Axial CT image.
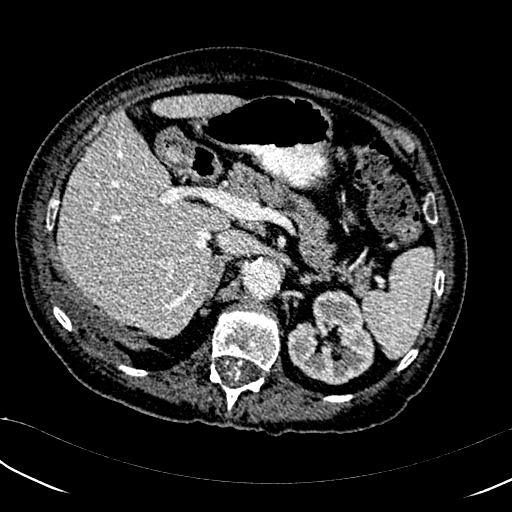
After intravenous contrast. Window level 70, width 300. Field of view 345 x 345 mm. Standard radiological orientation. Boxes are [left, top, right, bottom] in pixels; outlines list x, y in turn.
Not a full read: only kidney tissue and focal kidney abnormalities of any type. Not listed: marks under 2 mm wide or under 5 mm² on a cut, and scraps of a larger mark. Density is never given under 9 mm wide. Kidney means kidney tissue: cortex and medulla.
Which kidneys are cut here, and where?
There is no right kidney. Left kidney tissue: [286, 289, 376, 387].
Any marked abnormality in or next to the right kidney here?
No.
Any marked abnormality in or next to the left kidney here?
No. No focal abnormality is marked in the left kidney on this image.